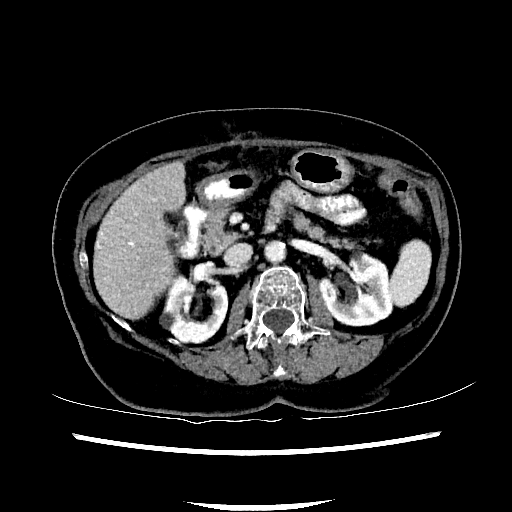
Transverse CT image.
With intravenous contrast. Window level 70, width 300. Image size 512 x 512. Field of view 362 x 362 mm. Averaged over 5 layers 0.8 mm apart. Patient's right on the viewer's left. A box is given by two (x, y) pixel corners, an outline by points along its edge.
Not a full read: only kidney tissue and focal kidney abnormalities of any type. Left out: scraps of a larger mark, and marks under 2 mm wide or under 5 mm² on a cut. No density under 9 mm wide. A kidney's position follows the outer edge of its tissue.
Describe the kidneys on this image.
Right kidney tissue: outline (179, 277) (185, 278) (194, 287) (193, 292) (187, 301) (181, 307) (181, 312) (188, 320) (194, 321) (196, 323) (201, 324) (205, 322) (214, 314) (214, 311) (216, 310) (216, 301) (214, 299) (214, 296) (209, 293) (210, 290) (215, 286) (223, 286) (226, 290) (228, 298) (228, 310) (225, 314) (224, 320) (218, 332) (202, 343) (183, 342) (170, 331) (176, 320) (176, 318) (173, 312) (164, 313) (164, 310) (166, 306) (166, 301) (172, 290) (172, 285). Left kidney (318, 251)-(393, 328).
13 x 12 mm lesion of the right kidney, lateral part, at (158, 311)-(177, 331); about 10 HU inside, lower than the kidney tissue beside it (about 175 HU). Lesion of the left kidney, anterior part, 10 x 7 mm, at (349, 249)-(364, 262).
Impression: two marked lesions on this image; the largest, on the right, measures 13 x 12 mm.